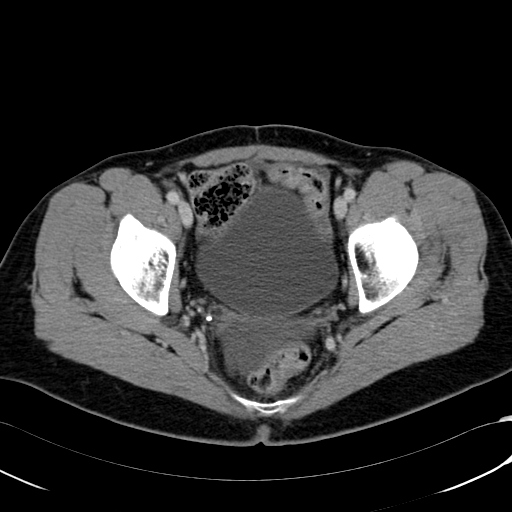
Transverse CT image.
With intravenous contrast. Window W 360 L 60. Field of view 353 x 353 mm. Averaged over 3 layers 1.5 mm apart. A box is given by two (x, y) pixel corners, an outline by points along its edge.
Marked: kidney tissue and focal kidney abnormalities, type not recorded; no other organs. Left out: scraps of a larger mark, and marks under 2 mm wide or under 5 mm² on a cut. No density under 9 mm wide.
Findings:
No kidney is on this slice, which lies about 14 cm below the level of the kidneys.